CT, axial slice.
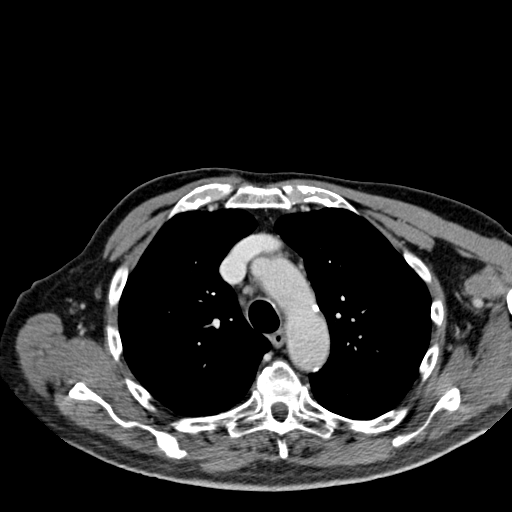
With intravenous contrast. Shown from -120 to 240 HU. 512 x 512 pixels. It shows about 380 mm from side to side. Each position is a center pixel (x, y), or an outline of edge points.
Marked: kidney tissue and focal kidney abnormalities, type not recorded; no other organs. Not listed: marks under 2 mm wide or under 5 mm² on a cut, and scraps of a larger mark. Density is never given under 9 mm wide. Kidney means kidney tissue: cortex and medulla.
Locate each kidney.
No kidney is on this slice, which lies roughly 20 cm above the level of the kidney.
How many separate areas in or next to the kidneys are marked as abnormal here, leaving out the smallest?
None.